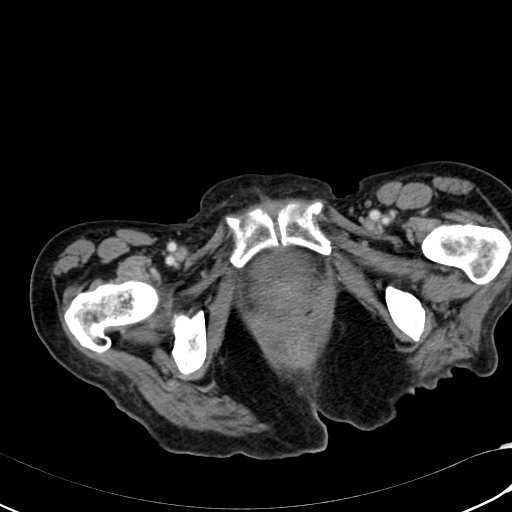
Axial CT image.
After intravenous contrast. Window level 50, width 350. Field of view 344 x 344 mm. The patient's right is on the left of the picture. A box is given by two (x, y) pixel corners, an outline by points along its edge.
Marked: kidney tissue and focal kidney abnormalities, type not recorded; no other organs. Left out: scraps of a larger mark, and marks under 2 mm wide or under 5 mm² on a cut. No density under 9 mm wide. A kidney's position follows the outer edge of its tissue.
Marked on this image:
No kidney is on this slice, which lies roughly 19 cm below the level of the kidneys.